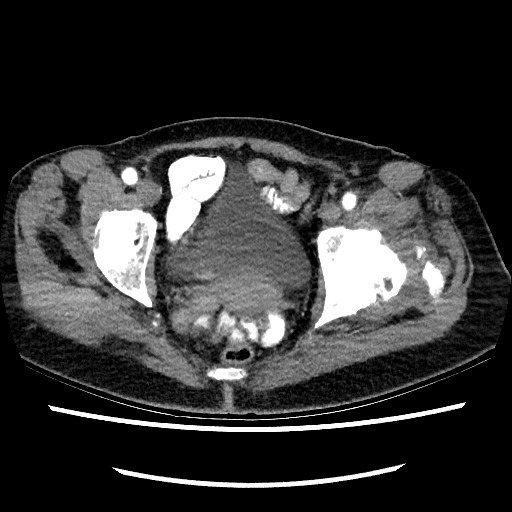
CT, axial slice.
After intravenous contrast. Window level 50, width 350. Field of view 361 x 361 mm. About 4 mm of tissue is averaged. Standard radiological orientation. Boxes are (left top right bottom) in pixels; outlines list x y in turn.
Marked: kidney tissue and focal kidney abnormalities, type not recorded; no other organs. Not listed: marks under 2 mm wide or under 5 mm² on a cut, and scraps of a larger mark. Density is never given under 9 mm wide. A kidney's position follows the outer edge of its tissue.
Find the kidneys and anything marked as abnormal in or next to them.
This slice is about 12 cm below the level of the kidneys and shows no kidney.